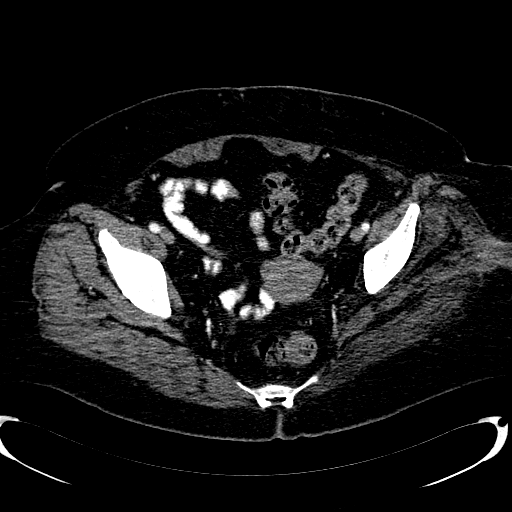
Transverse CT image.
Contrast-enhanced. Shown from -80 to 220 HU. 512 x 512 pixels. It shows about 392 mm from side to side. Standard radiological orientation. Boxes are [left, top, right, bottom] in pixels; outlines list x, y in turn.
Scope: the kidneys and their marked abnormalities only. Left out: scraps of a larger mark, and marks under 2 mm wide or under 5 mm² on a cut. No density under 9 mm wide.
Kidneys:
No kidney is on this slice, which lies roughly 15 cm below the level of the kidneys.